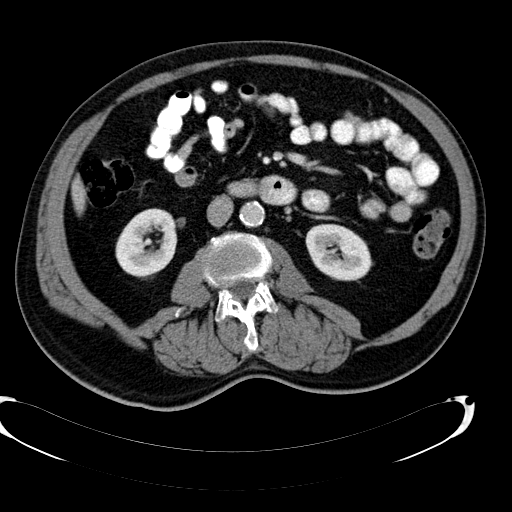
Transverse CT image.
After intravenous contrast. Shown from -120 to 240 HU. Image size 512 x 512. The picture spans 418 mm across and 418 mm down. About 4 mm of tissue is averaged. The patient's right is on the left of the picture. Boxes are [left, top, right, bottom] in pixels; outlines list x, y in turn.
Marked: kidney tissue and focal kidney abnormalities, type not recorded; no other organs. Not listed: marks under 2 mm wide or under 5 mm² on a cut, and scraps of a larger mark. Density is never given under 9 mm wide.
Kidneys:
Right kidney tissue: outline [147, 209, 162, 209, 170, 214, 175, 223, 177, 242, 173, 258, 168, 263, 167, 266, 156, 273, 150, 274, 149, 276, 134, 276, 133, 274, 127, 273, 120, 266, 119, 261, 117, 261, 116, 245, 126, 225, 137, 214, 144, 212]. Left kidney tissue: outline [321, 224, 333, 224, 347, 228, 352, 230, 365, 241, 367, 248, 370, 252, 371, 267, 369, 272, 364, 277, 355, 280, 336, 279, 329, 277, 327, 274, 323, 273, 316, 267, 314, 262, 312, 261, 309, 251, 307, 250, 306, 235, 310, 231, 310, 229], cut through its lower pole.
No lesion is recorded in the left kidney on this cut.